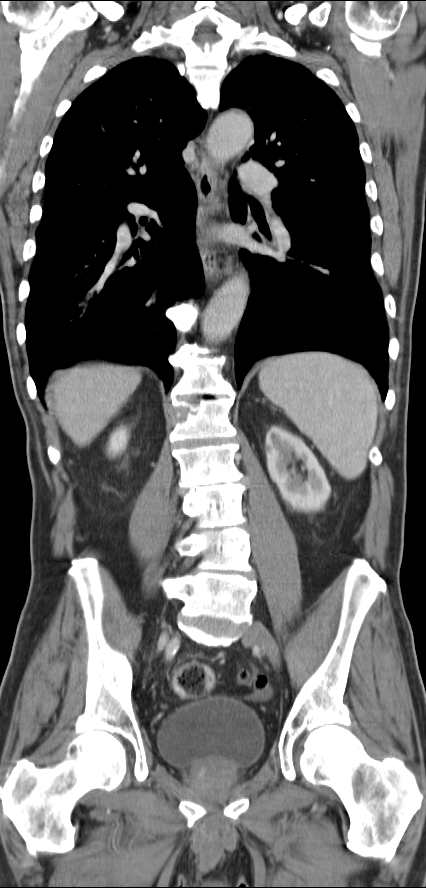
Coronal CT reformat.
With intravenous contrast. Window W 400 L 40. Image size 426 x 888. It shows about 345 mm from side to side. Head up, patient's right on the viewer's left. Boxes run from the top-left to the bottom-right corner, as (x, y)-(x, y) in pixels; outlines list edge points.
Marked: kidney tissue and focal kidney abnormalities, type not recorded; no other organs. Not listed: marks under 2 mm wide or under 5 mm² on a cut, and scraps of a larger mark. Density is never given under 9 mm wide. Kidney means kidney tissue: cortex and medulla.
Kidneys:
Right kidney (105, 424)-(132, 457). Left kidney tissue: (264, 424)-(333, 514).
- 6 x 4 mm abnormality of the left kidney, medial upper pole, at (264, 443)-(271, 452).
- Left renal abnormality, at (270, 432)-(276, 440); under 5 mm on this cut.